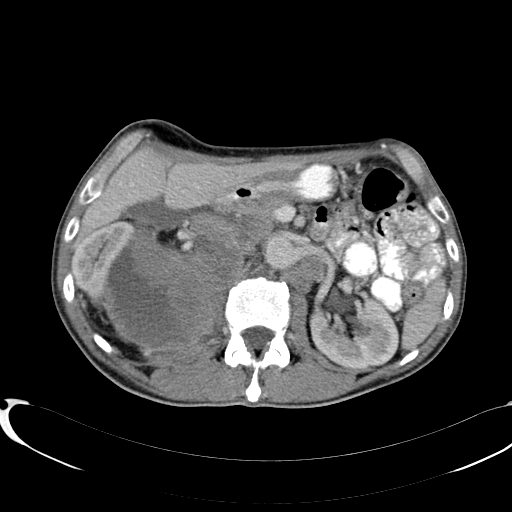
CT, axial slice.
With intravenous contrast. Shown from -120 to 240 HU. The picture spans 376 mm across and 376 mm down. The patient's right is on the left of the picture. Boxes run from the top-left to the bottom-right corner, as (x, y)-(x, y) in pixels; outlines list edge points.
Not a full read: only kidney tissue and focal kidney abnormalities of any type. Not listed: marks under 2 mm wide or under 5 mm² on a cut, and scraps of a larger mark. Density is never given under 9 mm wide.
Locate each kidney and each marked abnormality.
Right kidney (70, 220)-(138, 300). Left kidney (308, 298)-(401, 372); the slice crosses its mid portion.
No focal abnormality is marked in either kidney on this image.